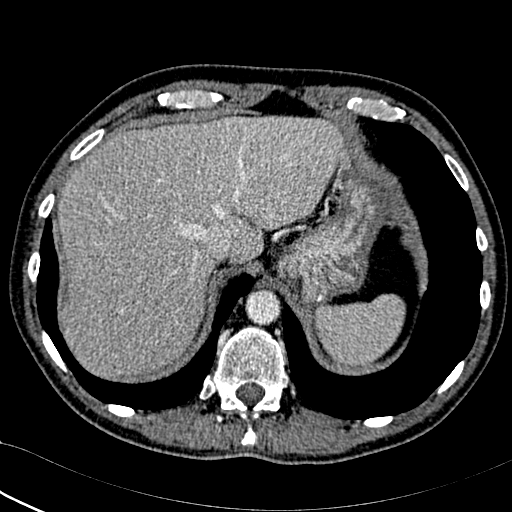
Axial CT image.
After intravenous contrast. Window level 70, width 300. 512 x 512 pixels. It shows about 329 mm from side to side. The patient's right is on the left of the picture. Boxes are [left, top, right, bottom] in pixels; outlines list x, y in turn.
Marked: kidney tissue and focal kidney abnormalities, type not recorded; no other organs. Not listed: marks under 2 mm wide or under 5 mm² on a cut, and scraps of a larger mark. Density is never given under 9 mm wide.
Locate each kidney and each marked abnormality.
This slice is less than 3 cm above the level of the kidney and shows no kidney.